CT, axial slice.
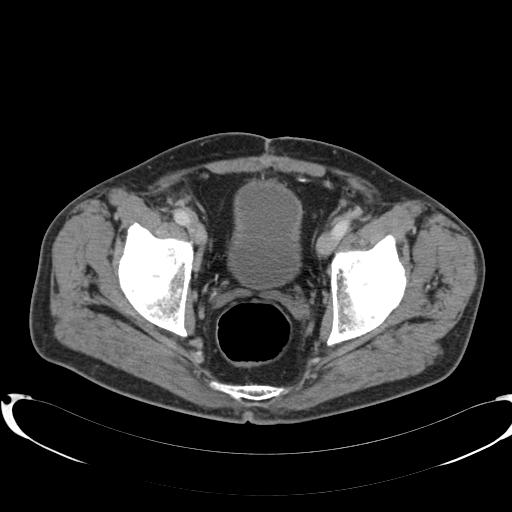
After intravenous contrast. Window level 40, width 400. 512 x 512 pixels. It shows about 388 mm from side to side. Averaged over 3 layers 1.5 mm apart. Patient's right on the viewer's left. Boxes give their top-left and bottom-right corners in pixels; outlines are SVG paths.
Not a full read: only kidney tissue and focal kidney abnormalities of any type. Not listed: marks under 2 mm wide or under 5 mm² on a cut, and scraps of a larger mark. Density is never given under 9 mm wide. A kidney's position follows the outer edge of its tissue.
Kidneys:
The slice lies below the level of the kidneys, by roughly 13 cm; no kidney tissue is cut.